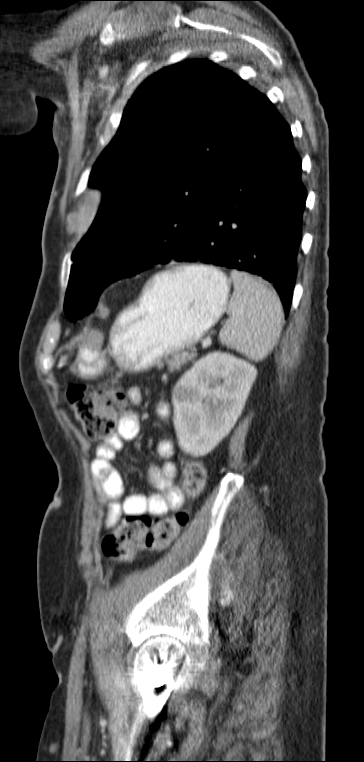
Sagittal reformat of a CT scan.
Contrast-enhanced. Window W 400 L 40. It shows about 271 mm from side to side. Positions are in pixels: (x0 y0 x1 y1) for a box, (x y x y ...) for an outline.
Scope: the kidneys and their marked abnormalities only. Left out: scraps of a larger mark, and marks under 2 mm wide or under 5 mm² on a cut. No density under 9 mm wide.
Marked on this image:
Left kidney (171 350 258 459).
Abnormality of the left kidney, anterior part, 9 x 7 mm, at (172 387 184 402).